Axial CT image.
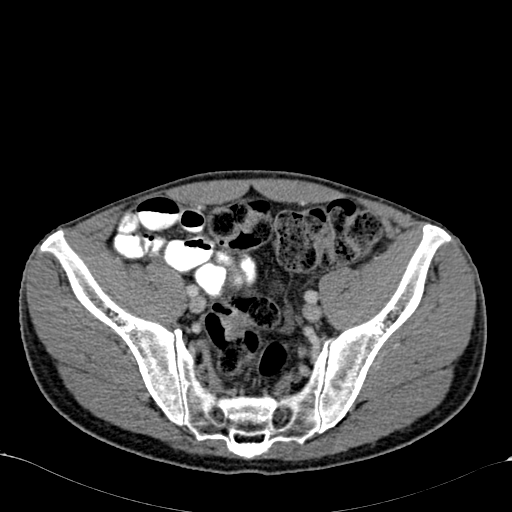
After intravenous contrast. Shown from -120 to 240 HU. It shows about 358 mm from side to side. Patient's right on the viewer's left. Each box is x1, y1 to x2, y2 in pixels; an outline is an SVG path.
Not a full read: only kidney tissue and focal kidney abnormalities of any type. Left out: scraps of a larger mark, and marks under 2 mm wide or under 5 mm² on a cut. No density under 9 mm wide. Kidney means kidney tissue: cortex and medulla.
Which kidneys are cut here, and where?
The slice lies below the level of the kidney, by roughly 10 cm; no kidney tissue is cut.
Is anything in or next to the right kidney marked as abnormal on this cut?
No.
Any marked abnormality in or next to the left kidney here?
No.